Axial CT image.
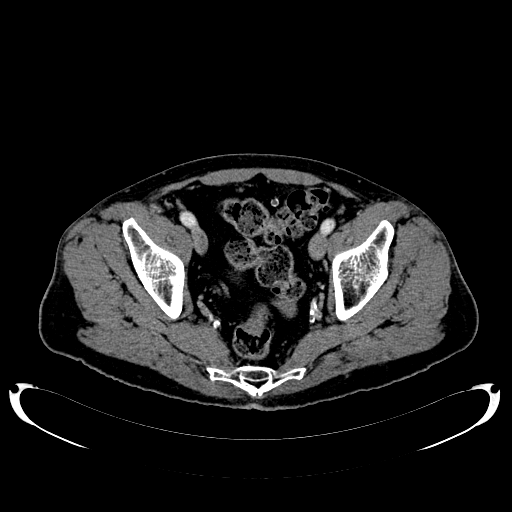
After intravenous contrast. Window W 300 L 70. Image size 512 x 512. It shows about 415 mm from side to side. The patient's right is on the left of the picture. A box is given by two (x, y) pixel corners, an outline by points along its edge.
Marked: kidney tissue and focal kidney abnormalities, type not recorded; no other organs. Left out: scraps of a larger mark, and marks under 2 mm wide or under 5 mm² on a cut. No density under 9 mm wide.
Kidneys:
This slice is roughly 14 cm below the level of the kidneys and shows no kidney.